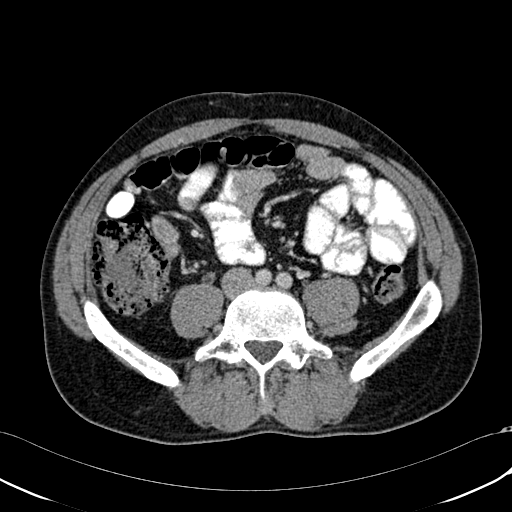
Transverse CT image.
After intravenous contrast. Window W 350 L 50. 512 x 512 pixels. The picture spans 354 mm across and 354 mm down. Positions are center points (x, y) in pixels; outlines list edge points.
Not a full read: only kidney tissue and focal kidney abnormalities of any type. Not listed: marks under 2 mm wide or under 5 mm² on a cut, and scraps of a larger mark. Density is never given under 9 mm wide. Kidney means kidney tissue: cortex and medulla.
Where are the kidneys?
No kidney is on this slice, which lies roughly 3 cm below the level of the kidneys.
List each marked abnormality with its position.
None.